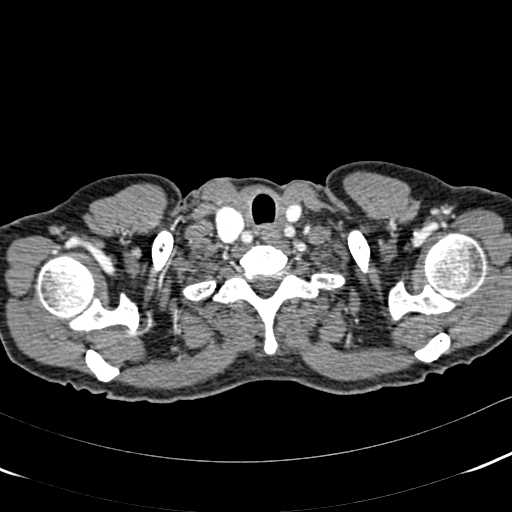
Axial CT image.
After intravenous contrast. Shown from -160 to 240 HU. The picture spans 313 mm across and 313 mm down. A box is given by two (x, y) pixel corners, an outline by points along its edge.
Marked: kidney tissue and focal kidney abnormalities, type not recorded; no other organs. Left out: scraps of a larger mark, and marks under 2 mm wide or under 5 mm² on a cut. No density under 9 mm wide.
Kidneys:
This slice is about 24 cm above the level of the kidneys and shows no kidney.